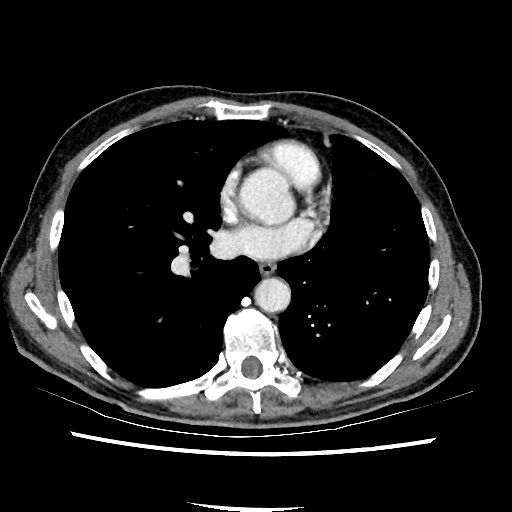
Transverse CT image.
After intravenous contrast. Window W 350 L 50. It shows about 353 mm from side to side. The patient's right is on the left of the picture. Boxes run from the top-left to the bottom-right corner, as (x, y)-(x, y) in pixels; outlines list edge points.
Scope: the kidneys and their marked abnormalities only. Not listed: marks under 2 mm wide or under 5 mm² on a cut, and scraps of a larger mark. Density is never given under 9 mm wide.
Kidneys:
This slice is about 9 cm above the level of the kidneys and shows no kidney.